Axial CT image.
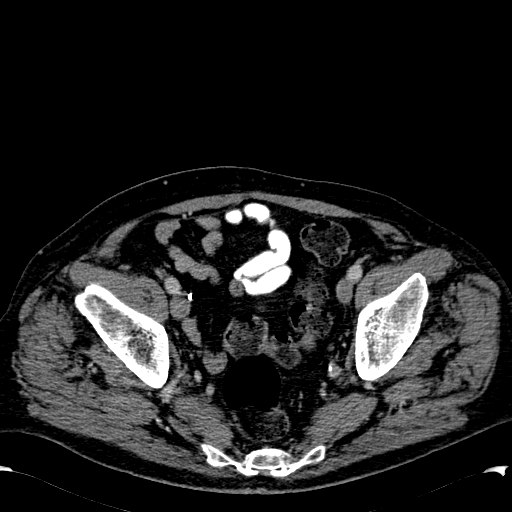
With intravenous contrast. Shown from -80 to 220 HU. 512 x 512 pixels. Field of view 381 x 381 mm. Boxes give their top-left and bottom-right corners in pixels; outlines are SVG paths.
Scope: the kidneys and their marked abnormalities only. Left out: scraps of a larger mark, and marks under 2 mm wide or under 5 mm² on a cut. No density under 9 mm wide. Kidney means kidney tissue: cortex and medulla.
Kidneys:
The slice lies below the level of the kidneys, by roughly 14 cm; no kidney tissue is cut.